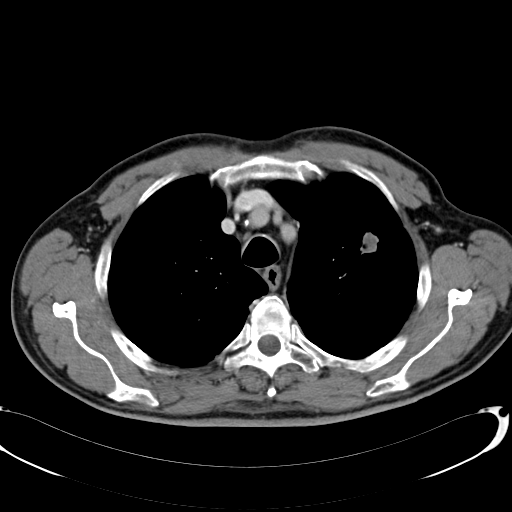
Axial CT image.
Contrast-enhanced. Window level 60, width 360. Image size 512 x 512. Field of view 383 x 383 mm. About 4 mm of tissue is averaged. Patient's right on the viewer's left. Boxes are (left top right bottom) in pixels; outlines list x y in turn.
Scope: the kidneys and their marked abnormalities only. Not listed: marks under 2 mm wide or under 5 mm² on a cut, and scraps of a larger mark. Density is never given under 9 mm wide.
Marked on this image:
No kidney is on this slice, which lies about 25 cm above the level of the kidneys.